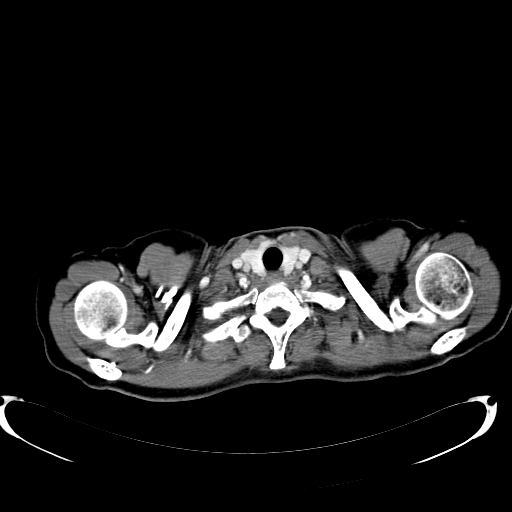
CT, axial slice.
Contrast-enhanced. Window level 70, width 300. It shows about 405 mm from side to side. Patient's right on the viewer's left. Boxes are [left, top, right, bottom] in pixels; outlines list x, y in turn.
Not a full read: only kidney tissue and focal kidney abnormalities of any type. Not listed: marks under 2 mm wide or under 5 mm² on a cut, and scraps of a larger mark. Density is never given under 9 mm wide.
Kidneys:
No kidney is on this slice, which lies roughly 27 cm above the level of the kidney.